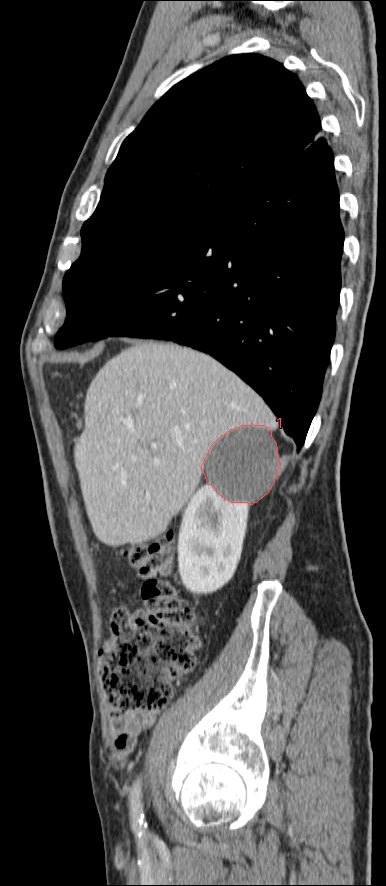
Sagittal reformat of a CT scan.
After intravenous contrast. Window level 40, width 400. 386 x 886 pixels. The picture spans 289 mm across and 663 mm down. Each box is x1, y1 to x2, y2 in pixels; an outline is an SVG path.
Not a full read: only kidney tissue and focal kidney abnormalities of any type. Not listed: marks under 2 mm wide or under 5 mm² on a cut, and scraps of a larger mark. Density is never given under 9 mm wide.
Right kidney tissue: outline M207 483H212L215 485L216 488L229 499L233 501H249L252 503V506L248 509V519L247 525L245 527L243 547L240 552V557L237 561V567L231 579L213 592H193L185 585L181 577L179 557L180 529L181 524L183 522L184 511L187 508L188 503L195 493Z.
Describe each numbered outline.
1. Focal abnormality of the right kidney, posterior upper pole, 6.0 x 5.3 cm, attenuation near 35 HU, darker than the nearby kidney tissue (about 145 HU).